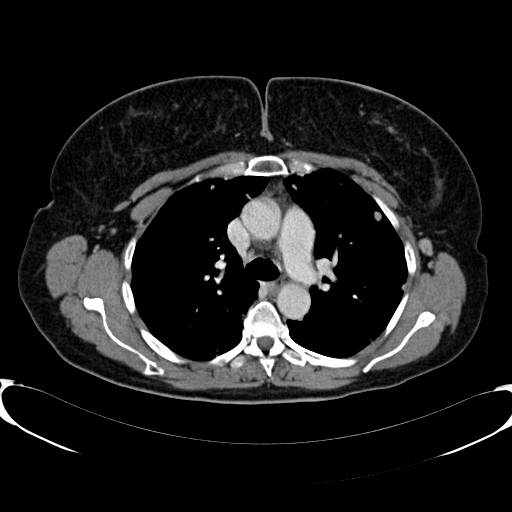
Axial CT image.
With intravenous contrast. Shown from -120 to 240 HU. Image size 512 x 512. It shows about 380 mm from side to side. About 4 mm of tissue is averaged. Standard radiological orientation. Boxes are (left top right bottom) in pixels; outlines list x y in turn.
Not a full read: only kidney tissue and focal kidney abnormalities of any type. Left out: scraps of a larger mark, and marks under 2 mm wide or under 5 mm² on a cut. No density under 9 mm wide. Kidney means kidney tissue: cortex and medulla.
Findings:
This slice is roughly 13 cm above the level of the kidneys and shows no kidney.